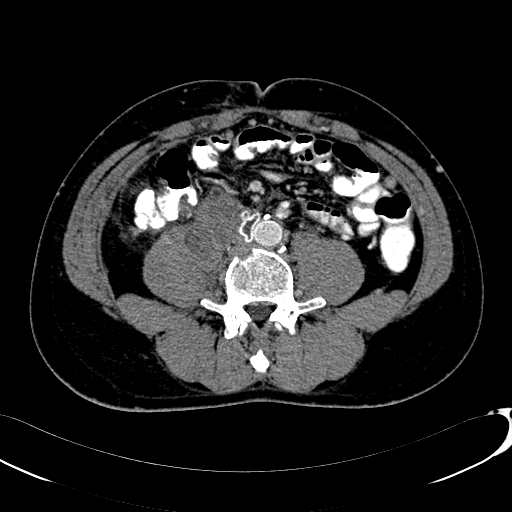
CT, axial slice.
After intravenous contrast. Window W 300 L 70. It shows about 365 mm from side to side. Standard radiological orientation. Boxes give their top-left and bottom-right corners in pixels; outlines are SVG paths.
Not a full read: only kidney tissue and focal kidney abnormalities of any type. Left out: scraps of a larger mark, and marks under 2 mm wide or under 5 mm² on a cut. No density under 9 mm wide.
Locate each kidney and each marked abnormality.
This slice is less than 3 cm below the level of the kidneys and shows no kidney.